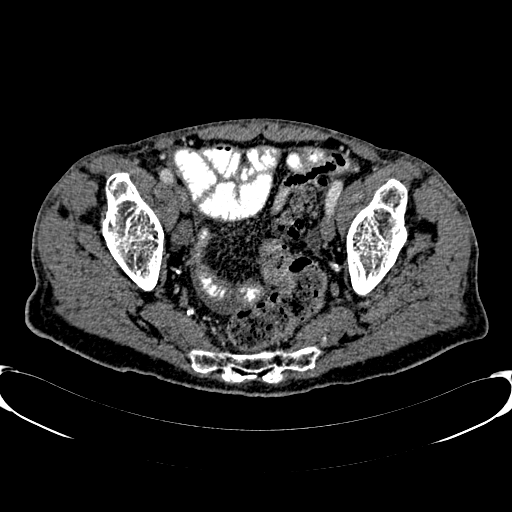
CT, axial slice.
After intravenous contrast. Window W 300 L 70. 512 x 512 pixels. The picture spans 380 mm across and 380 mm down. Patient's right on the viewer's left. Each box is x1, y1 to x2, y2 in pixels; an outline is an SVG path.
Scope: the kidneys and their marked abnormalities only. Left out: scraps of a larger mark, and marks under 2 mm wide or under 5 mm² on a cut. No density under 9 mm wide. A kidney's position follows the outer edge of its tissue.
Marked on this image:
No kidney is on this slice, which lies roughly 15 cm below the level of the kidneys.